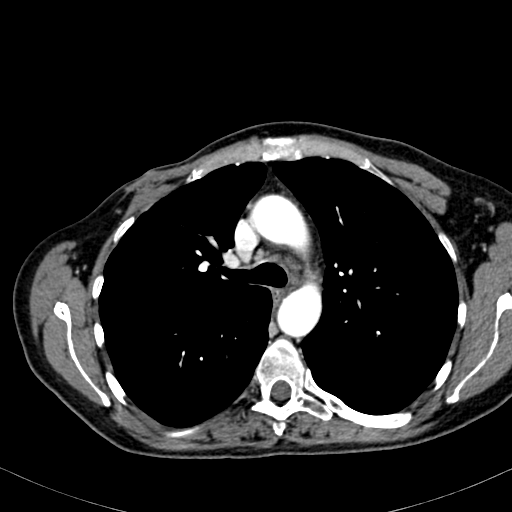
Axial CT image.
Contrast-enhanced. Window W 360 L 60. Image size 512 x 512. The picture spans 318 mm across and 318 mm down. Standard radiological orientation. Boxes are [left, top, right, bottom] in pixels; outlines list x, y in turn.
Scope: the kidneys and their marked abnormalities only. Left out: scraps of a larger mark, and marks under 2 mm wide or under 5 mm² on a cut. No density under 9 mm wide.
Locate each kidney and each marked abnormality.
This slice is about 17 cm above the level of the kidneys and shows no kidney.